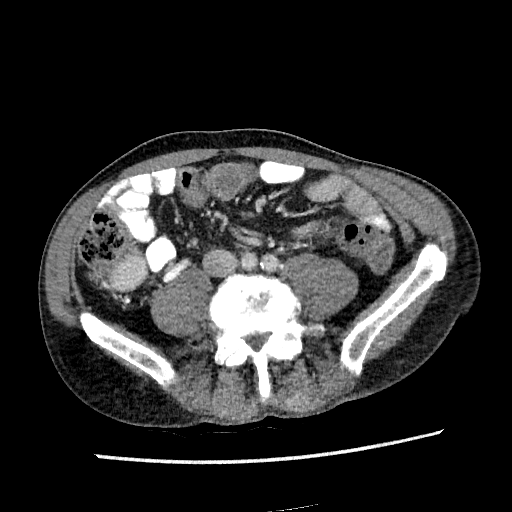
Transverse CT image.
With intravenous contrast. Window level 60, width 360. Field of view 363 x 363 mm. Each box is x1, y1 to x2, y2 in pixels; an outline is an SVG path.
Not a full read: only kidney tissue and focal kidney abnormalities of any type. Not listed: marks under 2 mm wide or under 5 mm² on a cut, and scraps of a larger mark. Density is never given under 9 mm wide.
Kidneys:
The slice lies below the level of the kidneys, by less than 3 cm; no kidney tissue is cut.